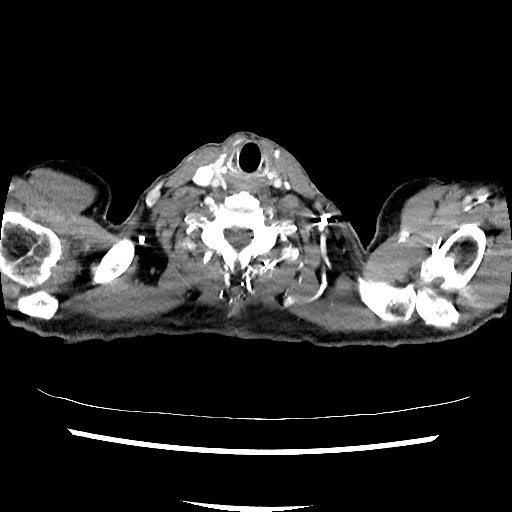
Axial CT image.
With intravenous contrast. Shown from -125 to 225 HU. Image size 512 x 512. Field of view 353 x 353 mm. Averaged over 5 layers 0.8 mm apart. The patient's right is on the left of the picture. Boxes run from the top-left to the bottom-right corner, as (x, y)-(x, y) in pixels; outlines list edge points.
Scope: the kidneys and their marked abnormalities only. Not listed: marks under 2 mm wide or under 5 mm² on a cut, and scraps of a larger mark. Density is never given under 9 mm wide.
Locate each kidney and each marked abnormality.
This slice is about 26 cm above the level of the kidneys and shows no kidney.